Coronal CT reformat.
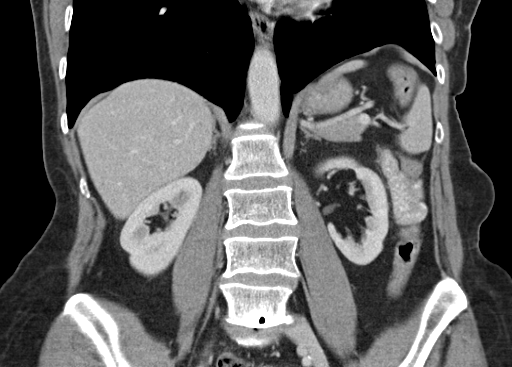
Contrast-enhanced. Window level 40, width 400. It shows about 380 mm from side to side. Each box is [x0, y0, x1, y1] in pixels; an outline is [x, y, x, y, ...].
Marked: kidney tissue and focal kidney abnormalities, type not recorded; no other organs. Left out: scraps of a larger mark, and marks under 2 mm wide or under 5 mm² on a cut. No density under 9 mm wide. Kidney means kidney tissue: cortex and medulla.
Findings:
Right kidney tissue: [119, 175, 204, 278]. Left kidney tissue: [319, 156, 390, 267].
No focal abnormality is recorded in either kidney on this cut.